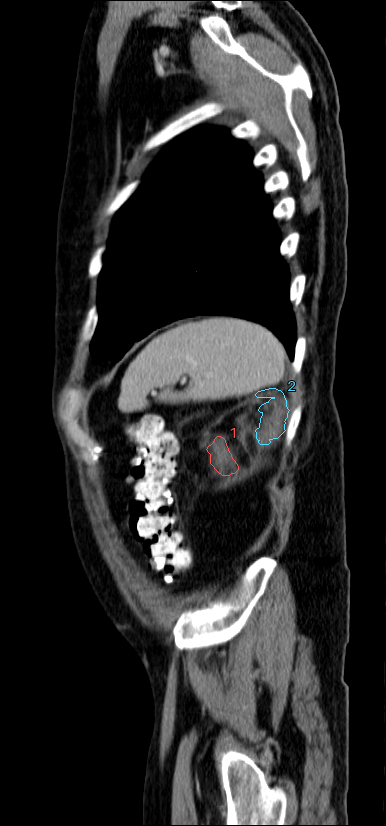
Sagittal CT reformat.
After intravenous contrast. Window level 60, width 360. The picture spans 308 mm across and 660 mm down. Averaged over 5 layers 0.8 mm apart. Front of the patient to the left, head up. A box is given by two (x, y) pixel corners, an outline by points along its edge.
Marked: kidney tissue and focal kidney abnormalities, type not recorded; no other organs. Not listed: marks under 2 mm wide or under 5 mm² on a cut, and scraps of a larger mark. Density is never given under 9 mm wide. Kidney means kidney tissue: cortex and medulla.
The left renal parenchyma is at (242, 394)-(279, 408).
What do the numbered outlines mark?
1. 30 mm focal abnormality of the left kidney, separate from the kidney tissue on this cut, joined to it elsewhere; mean about 15 HU.
2. The left kidney has a focal abnormality of 44 mm, attenuation near 20 HU.